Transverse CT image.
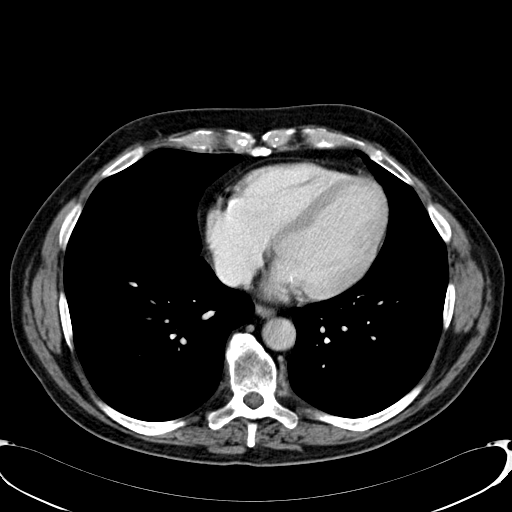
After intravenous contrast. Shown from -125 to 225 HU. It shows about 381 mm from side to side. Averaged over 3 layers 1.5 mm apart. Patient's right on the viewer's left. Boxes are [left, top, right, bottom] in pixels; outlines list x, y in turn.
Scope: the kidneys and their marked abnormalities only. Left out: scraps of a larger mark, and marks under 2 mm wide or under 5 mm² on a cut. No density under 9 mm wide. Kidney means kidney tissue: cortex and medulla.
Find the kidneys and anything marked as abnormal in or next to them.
No kidney is on this slice, which lies about 11 cm above the level of the kidneys.